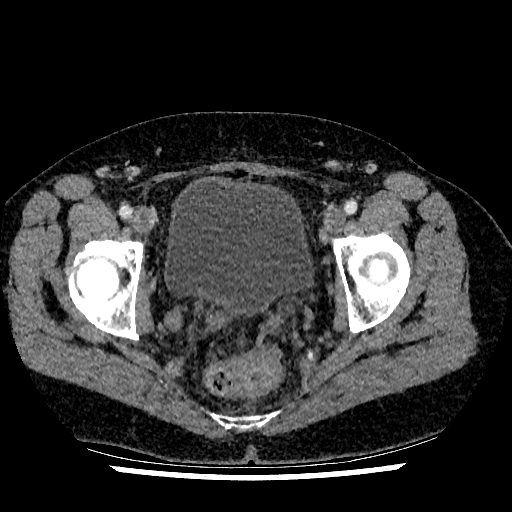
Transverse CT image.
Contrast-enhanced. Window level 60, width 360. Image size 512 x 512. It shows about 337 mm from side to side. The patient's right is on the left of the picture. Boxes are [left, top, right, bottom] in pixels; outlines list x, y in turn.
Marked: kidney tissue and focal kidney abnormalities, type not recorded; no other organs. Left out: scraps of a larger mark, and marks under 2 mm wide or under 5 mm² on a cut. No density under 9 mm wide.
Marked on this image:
The slice lies below the level of the kidneys, by about 15 cm; no kidney tissue is cut.